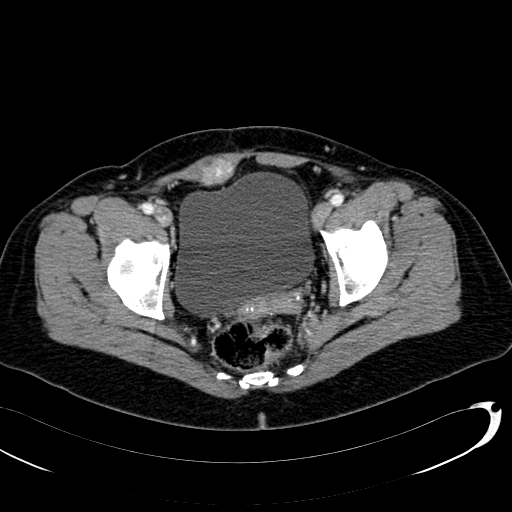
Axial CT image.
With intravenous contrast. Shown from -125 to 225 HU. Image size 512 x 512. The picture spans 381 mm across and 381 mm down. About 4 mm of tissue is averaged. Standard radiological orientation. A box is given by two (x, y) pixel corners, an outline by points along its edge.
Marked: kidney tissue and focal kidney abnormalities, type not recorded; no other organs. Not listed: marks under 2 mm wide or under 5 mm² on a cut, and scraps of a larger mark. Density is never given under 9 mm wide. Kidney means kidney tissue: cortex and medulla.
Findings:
This slice is roughly 12 cm below the level of the kidneys and shows no kidney.